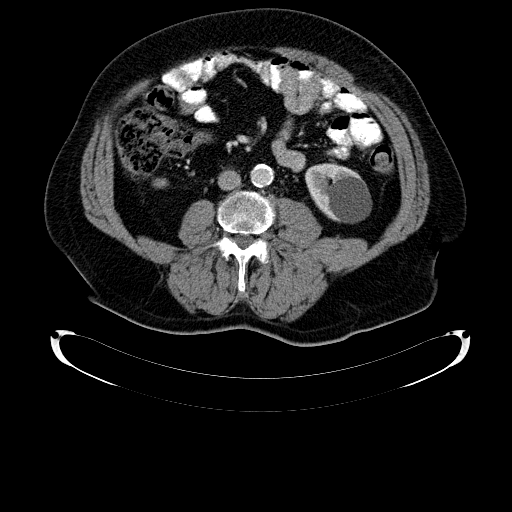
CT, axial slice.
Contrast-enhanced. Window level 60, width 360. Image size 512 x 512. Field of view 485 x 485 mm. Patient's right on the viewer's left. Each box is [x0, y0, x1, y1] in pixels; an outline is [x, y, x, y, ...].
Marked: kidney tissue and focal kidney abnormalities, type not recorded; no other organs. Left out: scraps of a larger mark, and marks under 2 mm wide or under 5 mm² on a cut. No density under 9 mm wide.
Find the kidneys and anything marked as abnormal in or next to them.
Right kidney tissue: [153, 176, 169, 189]. Left kidney tissue: outline [322, 164, 334, 164, 342, 166, 356, 172, 359, 176, 348, 176, 336, 182, 331, 181, 330, 179, 328, 180, 328, 184, 330, 186, 326, 191, 328, 196, 328, 204, 332, 213, 341, 223, 330, 219, 318, 207, 314, 199, 312, 198, 306, 184, 305, 174, 307, 170, 312, 166], cut through its lower pole.
The left kidney has a focal abnormality of 48 x 44 mm, posterolateral part, outline [347, 176, 357, 176, 364, 181, 370, 192, 373, 202, 371, 214, 359, 223, 346, 223, 340, 221, 332, 214, 328, 205, 328, 197, 326, 190, 334, 182]; average density 5 HU, near water density.
The right kidney shows no marked focal abnormality here.